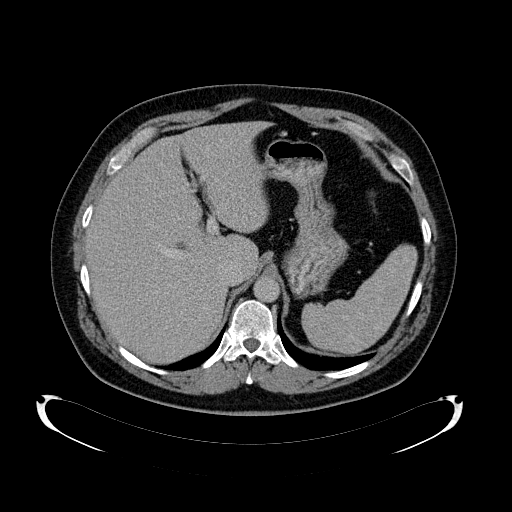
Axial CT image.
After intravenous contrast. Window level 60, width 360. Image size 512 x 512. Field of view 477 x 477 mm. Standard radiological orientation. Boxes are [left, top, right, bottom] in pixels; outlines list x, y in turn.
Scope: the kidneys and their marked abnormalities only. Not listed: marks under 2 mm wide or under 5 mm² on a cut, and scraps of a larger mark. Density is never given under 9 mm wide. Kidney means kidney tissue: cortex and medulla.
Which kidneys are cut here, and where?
No kidney is on this slice, which lies roughly 3 cm above the level of the kidneys.
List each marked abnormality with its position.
None.